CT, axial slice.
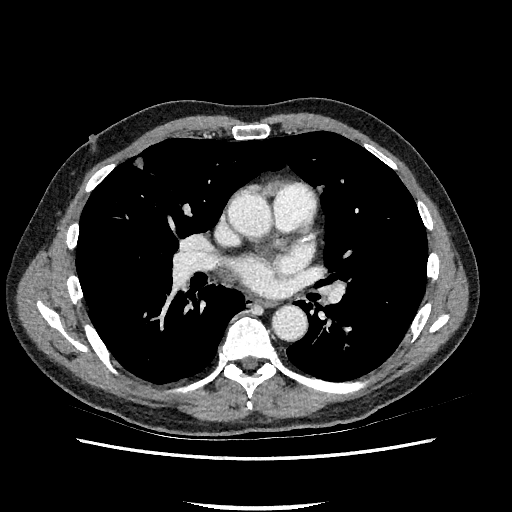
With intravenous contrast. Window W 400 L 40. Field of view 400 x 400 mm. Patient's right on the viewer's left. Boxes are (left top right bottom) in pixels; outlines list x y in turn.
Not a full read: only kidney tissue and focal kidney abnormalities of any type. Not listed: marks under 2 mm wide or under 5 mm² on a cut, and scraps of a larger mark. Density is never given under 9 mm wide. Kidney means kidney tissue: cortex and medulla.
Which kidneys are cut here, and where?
The slice lies above the level of the kidneys, by about 13 cm; no kidney tissue is cut.
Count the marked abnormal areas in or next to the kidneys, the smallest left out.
None.